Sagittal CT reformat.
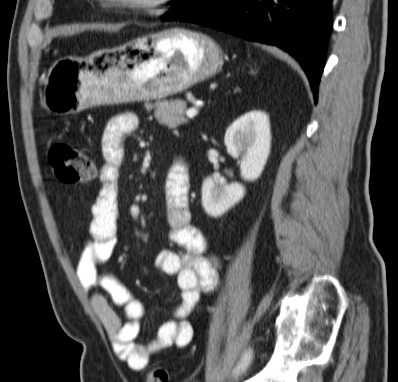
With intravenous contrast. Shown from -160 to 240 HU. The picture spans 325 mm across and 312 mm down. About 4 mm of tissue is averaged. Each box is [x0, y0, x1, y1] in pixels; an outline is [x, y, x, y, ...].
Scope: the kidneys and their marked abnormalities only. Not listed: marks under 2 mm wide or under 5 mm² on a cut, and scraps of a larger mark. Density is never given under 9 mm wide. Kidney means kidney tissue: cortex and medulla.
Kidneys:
Left kidney tissue: in two parts, outline [210, 175, 215, 176, 220, 185, 225, 185, 232, 182, 242, 182, 245, 187, 245, 193, 242, 199, 225, 214, 216, 218, 208, 215, 201, 204, 202, 183, 205, 178] and outline [253, 109, 260, 109, 267, 113, 269, 116, 271, 145, 268, 159, 259, 177, 254, 181, 244, 182, 240, 168, 240, 164, 242, 162, 239, 159, 234, 158, 227, 151, 225, 145, 225, 134, 227, 128, 235, 119, 237, 119, 245, 112, 248, 112].
The left kidney shows no marked focal lesion here.